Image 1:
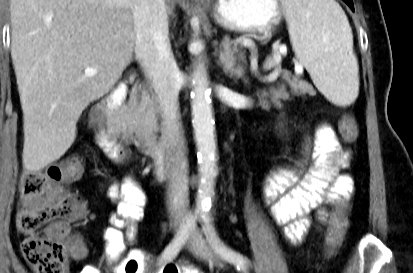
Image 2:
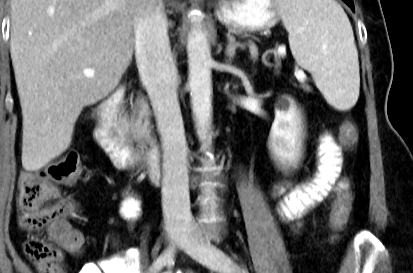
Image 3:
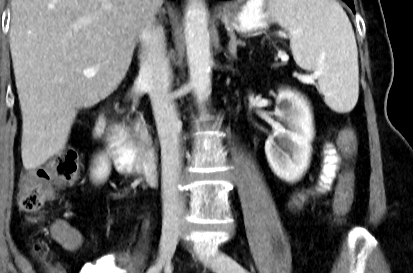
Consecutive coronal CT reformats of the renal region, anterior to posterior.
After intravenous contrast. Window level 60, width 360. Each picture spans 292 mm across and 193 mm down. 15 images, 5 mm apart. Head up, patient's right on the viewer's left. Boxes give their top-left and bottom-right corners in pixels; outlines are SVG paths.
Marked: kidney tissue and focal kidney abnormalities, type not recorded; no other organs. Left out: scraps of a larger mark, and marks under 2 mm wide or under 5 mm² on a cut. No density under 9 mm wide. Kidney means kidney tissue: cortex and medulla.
Left kidney: first seen on image 2. Right kidney: first seen on image 3. Image 2: left kidney outline M289 99L292 100L296 109L299 111L300 119L304 122L300 158L292 166H287L272 158L270 149V135L274 126L275 109H287L290 105Z. The left kidney has a lesion of 11 x 9 mm, anterior mid portion, on images 2 to 3, widest on image 2 at x1=273 y1=96 x2=290 y2=111; average density 15 HU, lower than the kidney tissue beside it (about 195 HU).
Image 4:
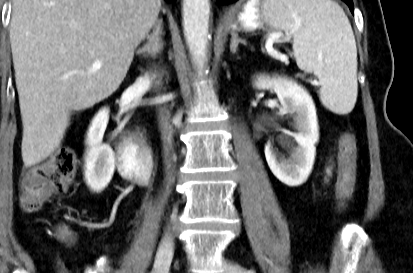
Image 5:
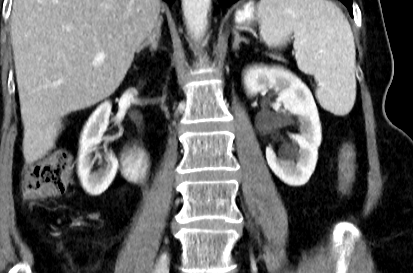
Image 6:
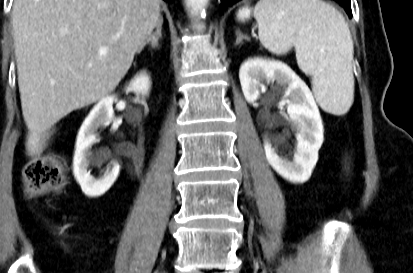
Image 4: right kidney x1=82 y1=106 x2=116 y2=191 and left kidney x1=253 y1=75 x2=321 y2=188.
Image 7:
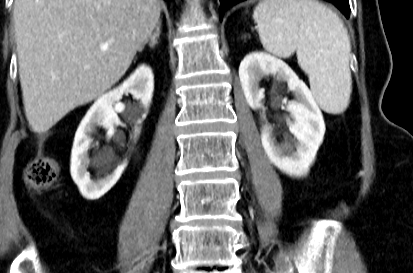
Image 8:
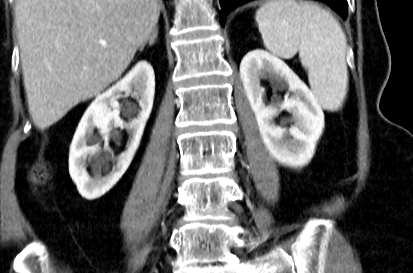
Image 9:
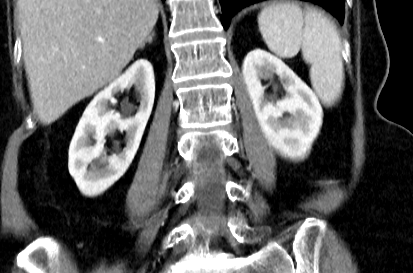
Image 9: right kidney x1=66 y1=57 x2=157 y2=197 and left kidney x1=241 y1=47 x2=325 y2=160. Images 7 to 9: no lesion recorded.
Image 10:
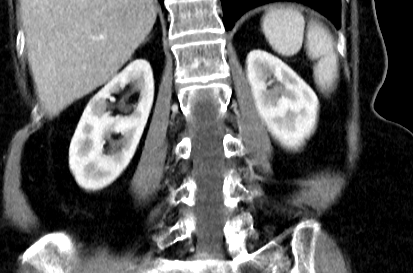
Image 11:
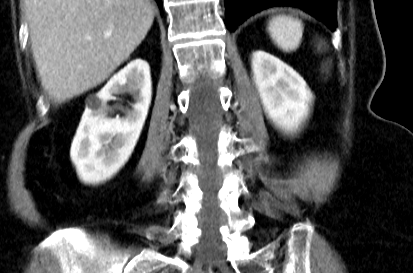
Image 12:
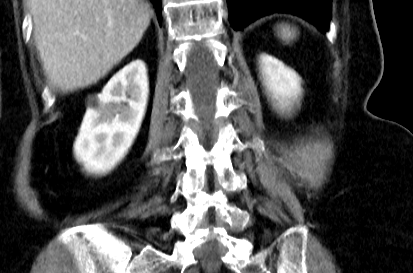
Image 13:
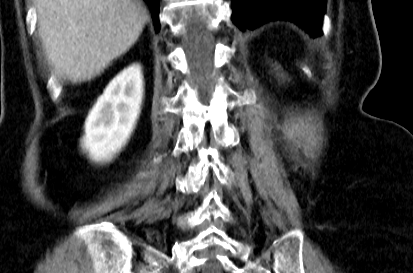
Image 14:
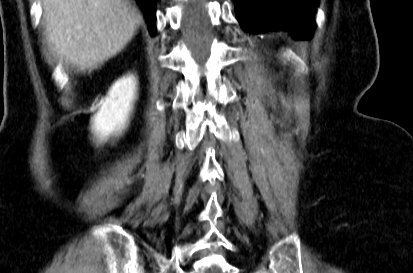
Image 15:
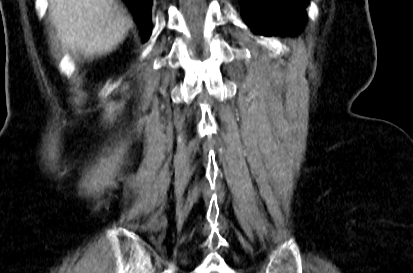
On image 11, right kidney outline M136 59L145 60L149 65V72L152 81V92L150 97V107L148 116L136 141L135 147L118 172L114 173L104 181L99 183L86 182L80 178L74 164L71 161L72 139L75 136L80 125L85 109L87 107L96 112L101 110L104 107L102 101L96 95L114 75L117 74L130 62Z and left kidney x1=250 y1=49 x2=313 y2=132. The right kidney has a lesion of 15 x 12 mm, lateral part, at the junction of the mid portion and upper pole, on images 11 to 12, widest on image 11 at x1=84 y1=92 x2=105 y2=113; average density 20 HU, hypodense to the adjacent parenchyma (175 HU). Left kidney: last seen on image 12. Right kidney: last seen on image 14.
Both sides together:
The right kidney measures about 11 cm from pole to pole (tissue volume about 100 mL), with one marked lesion.
The left kidney measures about 10.5 cm from pole to pole (tissue volume about 100 mL), with one marked lesion.